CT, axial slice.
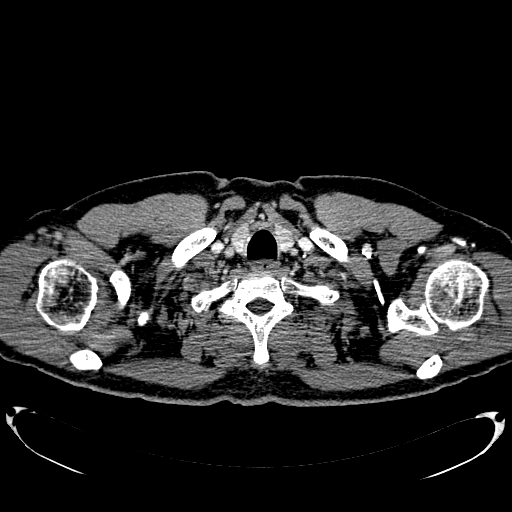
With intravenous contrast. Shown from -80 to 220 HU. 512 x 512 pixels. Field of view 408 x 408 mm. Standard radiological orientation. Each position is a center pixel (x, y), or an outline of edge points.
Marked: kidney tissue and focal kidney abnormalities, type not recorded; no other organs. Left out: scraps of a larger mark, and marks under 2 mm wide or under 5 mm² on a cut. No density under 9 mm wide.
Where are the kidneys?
The slice lies above the level of the kidneys, by about 31 cm; no kidney tissue is cut.
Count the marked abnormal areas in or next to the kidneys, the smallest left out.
None.